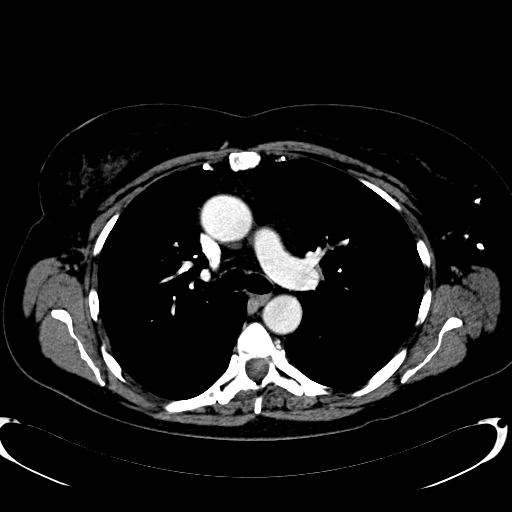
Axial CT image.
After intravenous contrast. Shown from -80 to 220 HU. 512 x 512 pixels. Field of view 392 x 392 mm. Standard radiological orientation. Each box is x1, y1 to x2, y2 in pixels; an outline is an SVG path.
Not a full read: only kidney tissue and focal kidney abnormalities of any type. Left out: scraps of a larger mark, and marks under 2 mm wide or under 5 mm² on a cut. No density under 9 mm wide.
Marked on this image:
This slice is roughly 19 cm above the level of the kidneys and shows no kidney.